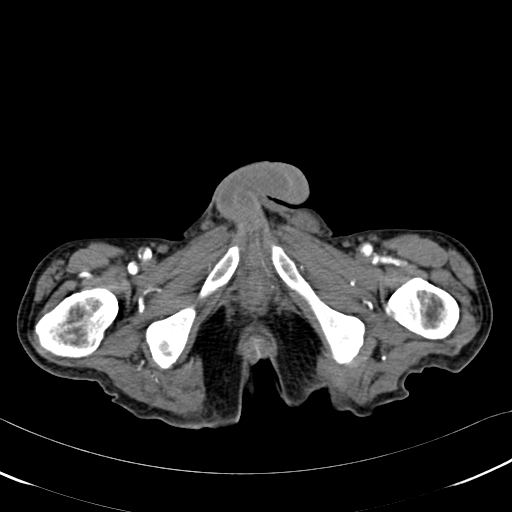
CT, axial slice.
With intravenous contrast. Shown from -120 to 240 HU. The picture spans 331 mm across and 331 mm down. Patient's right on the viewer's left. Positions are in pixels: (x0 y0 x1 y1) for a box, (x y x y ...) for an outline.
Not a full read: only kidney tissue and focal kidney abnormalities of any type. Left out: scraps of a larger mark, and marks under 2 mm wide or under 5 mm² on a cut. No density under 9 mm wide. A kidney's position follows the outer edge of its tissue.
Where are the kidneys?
No kidney is on this slice, which lies about 24 cm below the level of the kidneys.
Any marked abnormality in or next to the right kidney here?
No.
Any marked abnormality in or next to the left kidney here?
No.